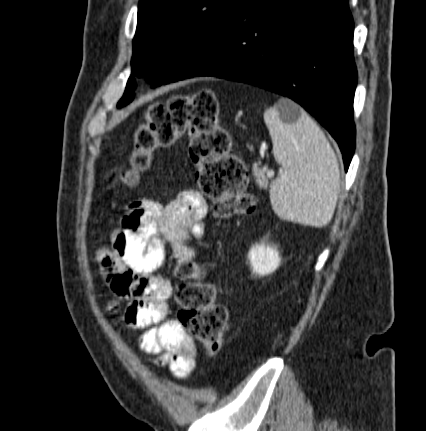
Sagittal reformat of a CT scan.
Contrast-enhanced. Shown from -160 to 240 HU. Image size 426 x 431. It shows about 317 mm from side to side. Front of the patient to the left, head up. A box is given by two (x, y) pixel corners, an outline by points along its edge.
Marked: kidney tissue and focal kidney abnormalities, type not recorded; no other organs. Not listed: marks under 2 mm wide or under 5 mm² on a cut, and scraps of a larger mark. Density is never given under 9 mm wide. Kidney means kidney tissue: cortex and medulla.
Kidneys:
Left kidney tissue: outline (262, 240) (266, 240) (271, 244) (276, 244) (280, 250) (281, 264) (276, 272) (274, 272) (270, 276) (259, 277) (254, 276) (249, 266) (248, 252) (253, 244) (256, 244).
No focal abnormality is marked in the left kidney on this image.